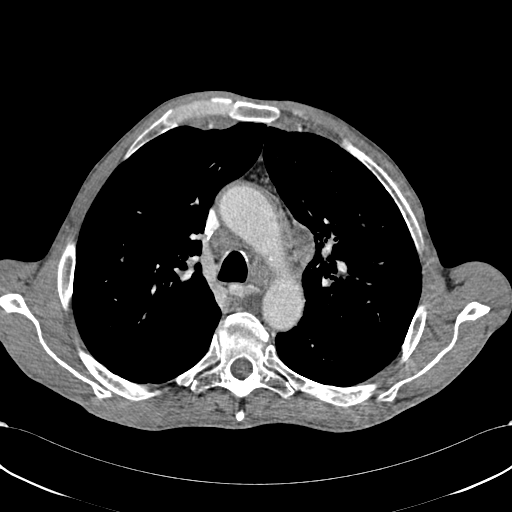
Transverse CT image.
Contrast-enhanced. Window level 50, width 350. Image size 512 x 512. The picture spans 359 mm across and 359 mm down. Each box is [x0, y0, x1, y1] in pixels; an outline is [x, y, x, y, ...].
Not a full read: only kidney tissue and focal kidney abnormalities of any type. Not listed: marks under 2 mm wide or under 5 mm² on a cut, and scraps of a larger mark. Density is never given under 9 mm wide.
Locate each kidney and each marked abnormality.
No kidney is on this slice, which lies roughly 22 cm above the level of the kidney.